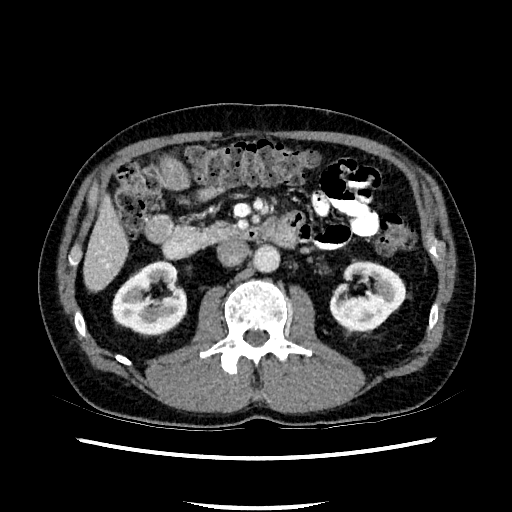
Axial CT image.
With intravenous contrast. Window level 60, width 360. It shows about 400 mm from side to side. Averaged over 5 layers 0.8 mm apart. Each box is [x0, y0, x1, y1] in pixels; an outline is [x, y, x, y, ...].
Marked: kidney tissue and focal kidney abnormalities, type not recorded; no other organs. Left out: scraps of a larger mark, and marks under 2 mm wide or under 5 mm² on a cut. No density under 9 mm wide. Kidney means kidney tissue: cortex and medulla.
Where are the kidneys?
Right kidney tissue: [110, 260, 188, 336]. Left kidney [328, 259, 408, 334].
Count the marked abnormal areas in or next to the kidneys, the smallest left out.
None.
No focal lesion is recorded in either kidney on this cut.